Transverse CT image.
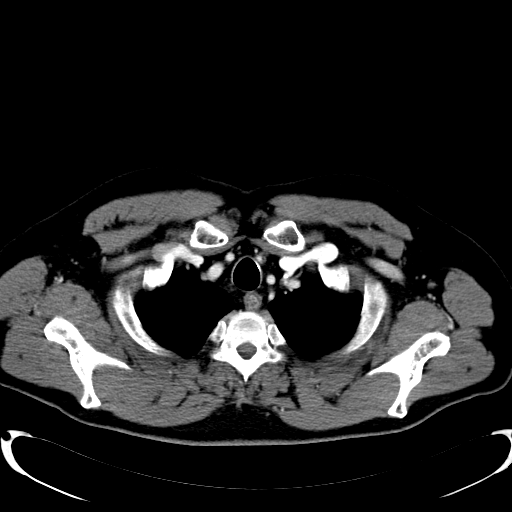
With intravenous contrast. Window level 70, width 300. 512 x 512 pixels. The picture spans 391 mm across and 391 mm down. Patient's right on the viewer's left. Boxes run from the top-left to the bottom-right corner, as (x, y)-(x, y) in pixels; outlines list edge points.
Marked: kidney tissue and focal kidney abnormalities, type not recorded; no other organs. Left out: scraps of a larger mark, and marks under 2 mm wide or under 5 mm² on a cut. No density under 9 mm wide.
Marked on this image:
This slice is about 29 cm above the level of the kidney and shows no kidney.